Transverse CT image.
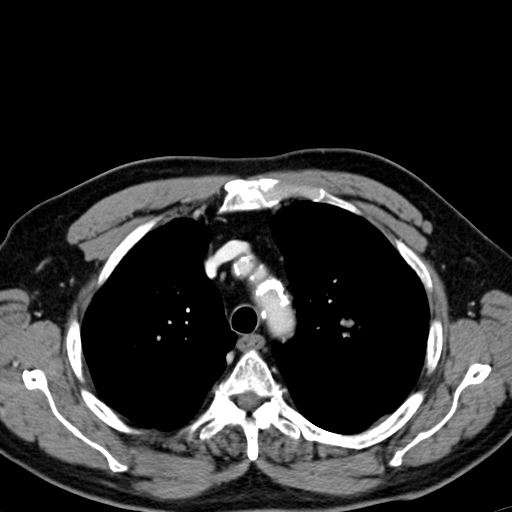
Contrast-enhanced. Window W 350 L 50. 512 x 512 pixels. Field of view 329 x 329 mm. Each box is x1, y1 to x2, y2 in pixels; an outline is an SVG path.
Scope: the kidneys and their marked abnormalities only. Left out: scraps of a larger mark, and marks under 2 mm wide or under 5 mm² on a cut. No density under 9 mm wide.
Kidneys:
The slice lies above the level of the kidneys, by roughly 17 cm; no kidney tissue is cut.